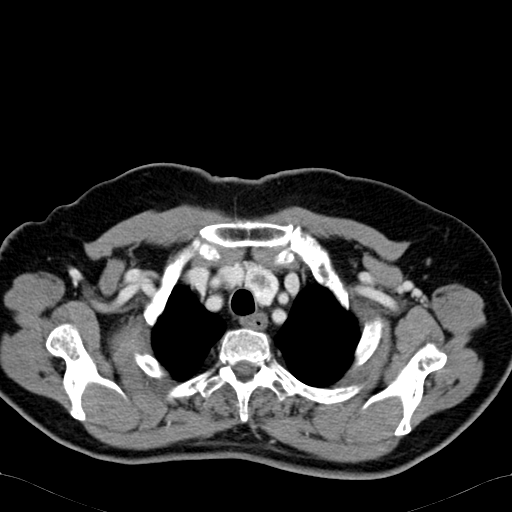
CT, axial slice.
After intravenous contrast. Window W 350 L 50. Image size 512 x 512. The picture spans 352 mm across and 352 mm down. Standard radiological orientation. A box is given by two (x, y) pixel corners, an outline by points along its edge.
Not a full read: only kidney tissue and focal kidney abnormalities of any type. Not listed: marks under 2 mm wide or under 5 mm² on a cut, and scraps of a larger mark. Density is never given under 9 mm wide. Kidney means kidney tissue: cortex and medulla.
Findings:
The slice lies above the level of the kidney, by about 24 cm; no kidney tissue is cut.